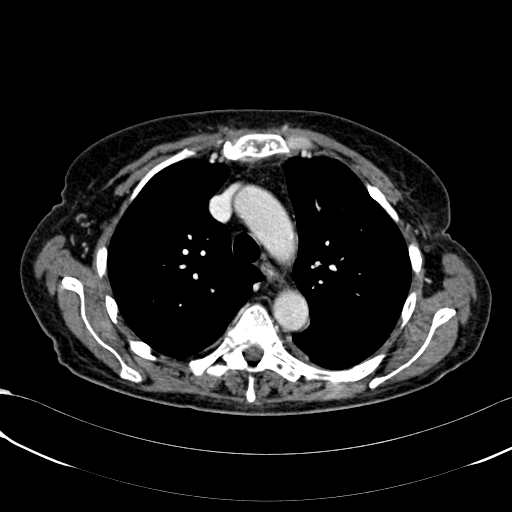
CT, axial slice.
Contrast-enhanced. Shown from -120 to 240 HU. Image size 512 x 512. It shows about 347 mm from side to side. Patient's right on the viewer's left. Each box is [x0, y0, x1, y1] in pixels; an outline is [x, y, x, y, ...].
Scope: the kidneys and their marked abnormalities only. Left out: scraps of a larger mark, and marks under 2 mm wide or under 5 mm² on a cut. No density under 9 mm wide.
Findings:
The slice lies above the level of the kidneys, by roughly 15 cm; no kidney tissue is cut.